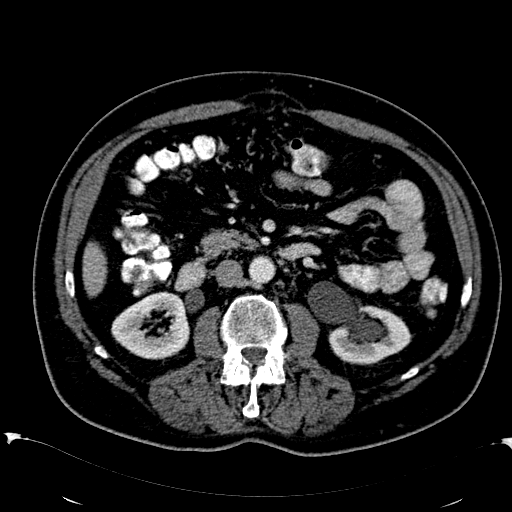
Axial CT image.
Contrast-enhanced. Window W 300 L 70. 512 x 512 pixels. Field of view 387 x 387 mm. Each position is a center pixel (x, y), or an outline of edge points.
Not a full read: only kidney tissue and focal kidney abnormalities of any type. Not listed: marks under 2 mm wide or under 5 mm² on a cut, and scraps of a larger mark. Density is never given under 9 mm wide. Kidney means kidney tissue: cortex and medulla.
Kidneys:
Right kidney tissue: outline (157, 292) (168, 292) (175, 294) (183, 301) (187, 313) (189, 335) (185, 346) (175, 355) (158, 359) (145, 359) (127, 349) (112, 336) (112, 322) (116, 316) (127, 308) (141, 301) (150, 294). Left kidney tissue: outline (363, 307) (383, 308) (385, 310) (392, 312) (402, 319) (411, 333) (411, 340) (409, 345) (402, 351) (395, 353) (394, 355) (383, 359) (377, 363) (372, 364) (350, 363) (342, 360) (337, 356) (329, 344) (329, 338) (333, 331) (340, 328) (347, 328) (350, 339) (360, 344) (368, 344) (376, 342) (380, 340) (384, 335) (384, 325) (370, 315) (364, 314) (362, 311).
No abnormality is recorded in either kidney on this cut.